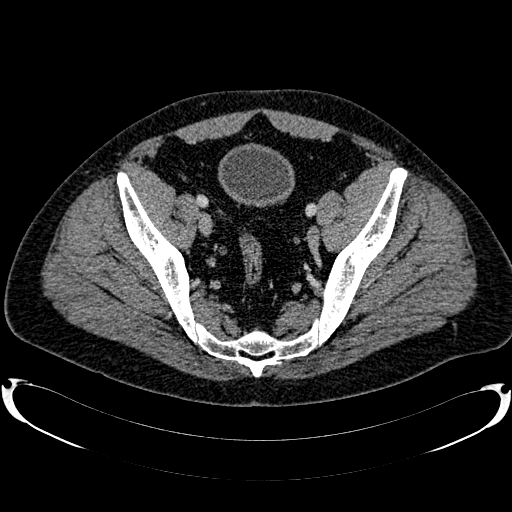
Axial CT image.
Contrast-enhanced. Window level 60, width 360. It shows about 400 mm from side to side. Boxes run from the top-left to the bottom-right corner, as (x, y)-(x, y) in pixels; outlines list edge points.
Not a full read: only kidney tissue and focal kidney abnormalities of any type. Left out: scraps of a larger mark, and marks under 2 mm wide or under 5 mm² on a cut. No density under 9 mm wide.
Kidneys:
No kidney is on this slice, which lies about 13 cm below the level of the kidneys.